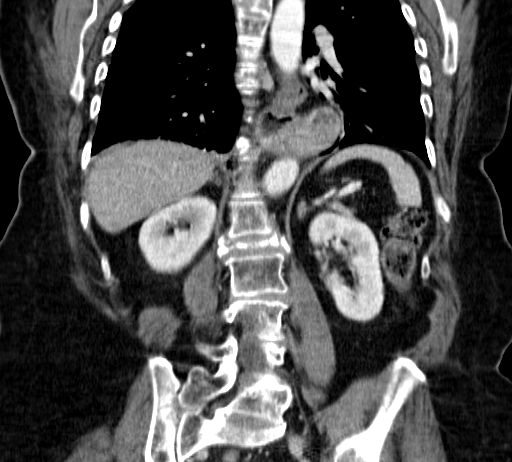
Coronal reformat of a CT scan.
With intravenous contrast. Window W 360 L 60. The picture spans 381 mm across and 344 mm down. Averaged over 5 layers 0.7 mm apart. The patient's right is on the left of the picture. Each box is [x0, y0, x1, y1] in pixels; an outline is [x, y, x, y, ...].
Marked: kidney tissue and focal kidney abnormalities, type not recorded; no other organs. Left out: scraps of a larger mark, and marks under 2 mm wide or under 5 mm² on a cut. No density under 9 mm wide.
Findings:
Right kidney tissue: [137, 194, 218, 273]. Left kidney [307, 210, 386, 323].
No focal abnormality is recorded in either kidney on this cut.